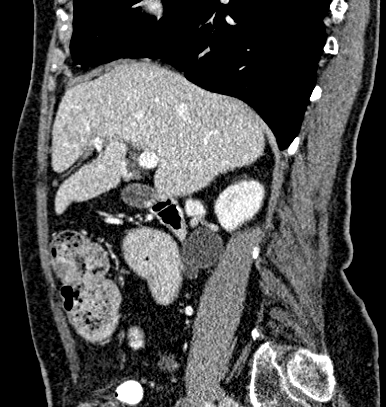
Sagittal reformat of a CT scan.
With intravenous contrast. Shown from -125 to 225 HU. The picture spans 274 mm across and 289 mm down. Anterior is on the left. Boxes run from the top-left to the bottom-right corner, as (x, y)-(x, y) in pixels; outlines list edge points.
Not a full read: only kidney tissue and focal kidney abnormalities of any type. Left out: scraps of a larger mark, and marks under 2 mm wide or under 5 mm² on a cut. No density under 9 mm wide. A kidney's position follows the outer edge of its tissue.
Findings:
Right kidney tissue: outline (241, 179) (253, 179) (262, 184) (265, 190) (264, 199) (262, 201) (261, 209) (254, 219) (245, 223) (238, 229) (227, 230) (223, 228) (217, 218) (217, 199) (227, 187).
No abnormality is recorded in the right kidney on this cut.